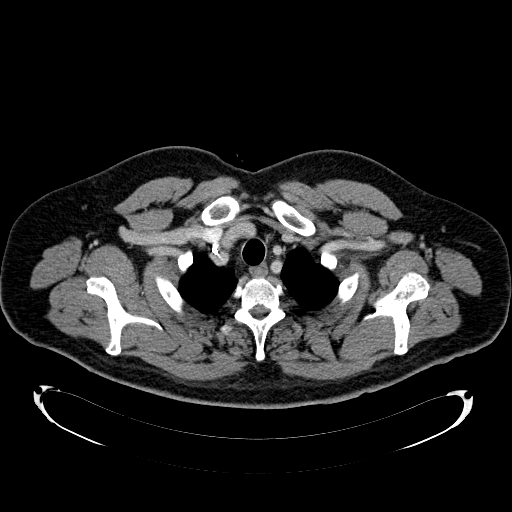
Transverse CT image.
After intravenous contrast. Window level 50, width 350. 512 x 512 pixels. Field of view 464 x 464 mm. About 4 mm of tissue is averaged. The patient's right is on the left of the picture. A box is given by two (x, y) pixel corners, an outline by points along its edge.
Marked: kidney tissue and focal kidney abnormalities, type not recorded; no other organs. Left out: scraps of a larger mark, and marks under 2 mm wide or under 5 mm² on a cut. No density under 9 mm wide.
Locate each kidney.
The slice lies above the level of the kidneys, by about 26 cm; no kidney tissue is cut.
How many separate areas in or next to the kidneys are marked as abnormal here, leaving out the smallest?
None.